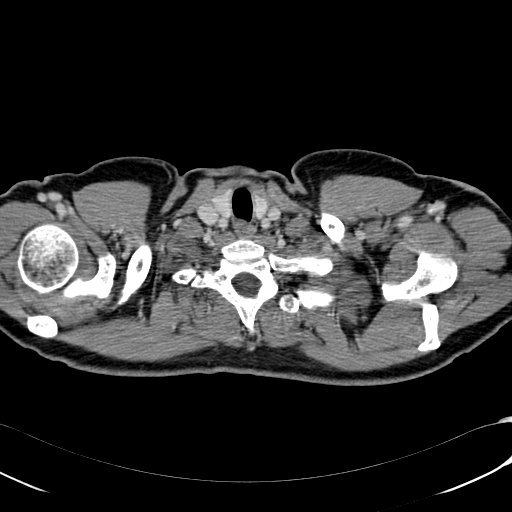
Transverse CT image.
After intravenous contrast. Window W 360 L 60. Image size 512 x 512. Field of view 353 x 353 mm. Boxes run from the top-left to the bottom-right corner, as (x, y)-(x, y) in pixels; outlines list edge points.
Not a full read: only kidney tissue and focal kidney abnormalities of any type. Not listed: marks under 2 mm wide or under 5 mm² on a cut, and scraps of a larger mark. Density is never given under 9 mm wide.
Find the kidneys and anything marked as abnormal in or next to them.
No kidney is on this slice, which lies roughly 27 cm above the level of the kidneys.